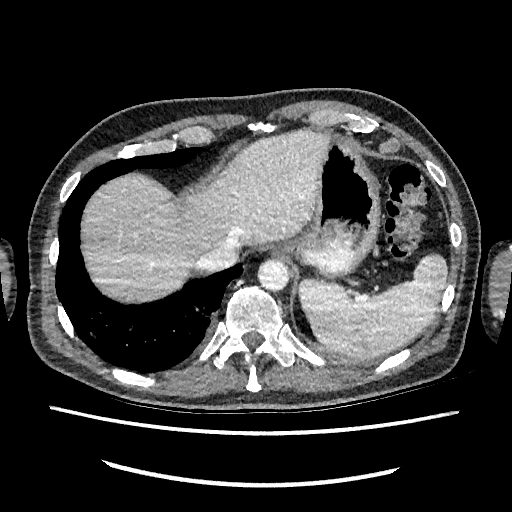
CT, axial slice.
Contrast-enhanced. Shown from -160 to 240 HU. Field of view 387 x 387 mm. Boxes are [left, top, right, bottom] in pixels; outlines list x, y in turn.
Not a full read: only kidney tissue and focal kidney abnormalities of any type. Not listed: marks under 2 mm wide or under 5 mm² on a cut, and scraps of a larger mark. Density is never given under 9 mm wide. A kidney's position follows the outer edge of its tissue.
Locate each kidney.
The slice lies above the level of the kidney, by about 4 cm; no kidney tissue is cut.
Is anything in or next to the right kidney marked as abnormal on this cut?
No.
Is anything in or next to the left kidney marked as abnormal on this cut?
No.